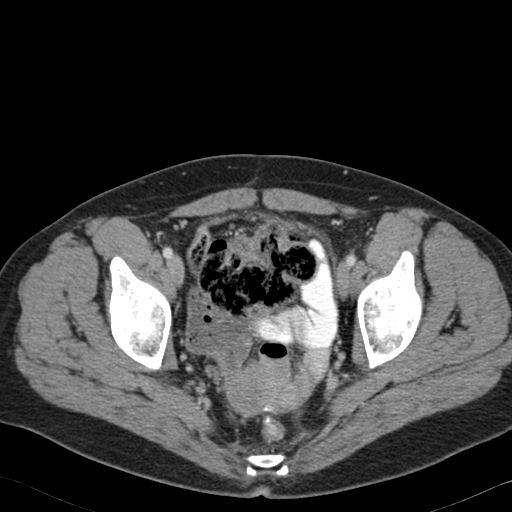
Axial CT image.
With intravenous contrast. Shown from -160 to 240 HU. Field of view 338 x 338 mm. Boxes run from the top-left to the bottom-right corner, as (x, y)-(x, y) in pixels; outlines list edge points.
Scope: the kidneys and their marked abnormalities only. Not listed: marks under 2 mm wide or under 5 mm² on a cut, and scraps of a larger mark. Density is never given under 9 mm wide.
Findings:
No kidney is on this slice, which lies about 13 cm below the level of the kidneys.